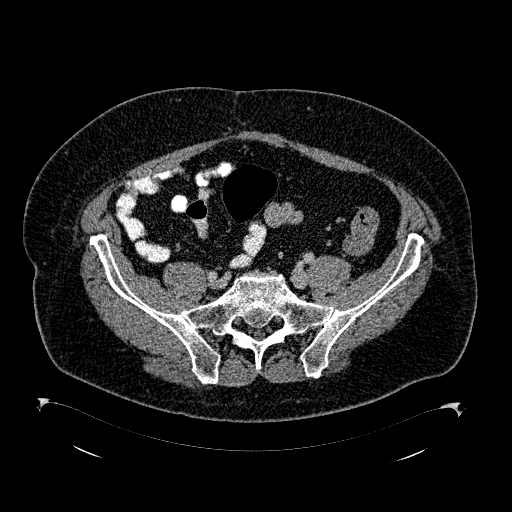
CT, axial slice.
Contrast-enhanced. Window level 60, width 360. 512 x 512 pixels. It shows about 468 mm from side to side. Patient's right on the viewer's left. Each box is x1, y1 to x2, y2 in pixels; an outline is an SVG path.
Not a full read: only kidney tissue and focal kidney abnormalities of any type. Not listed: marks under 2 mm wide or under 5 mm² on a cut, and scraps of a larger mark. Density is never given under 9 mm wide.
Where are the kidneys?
This slice is roughly 10 cm below the level of the kidneys and shows no kidney.
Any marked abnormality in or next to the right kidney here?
No.
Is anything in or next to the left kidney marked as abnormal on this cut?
No.